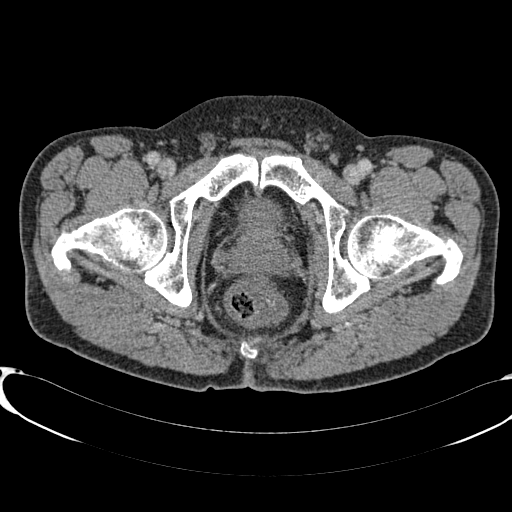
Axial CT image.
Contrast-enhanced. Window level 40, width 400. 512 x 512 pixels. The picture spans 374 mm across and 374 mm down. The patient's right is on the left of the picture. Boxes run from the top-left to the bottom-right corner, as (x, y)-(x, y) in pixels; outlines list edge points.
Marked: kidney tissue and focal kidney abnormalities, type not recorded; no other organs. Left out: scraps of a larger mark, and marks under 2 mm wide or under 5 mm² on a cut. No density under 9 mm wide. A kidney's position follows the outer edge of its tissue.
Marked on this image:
The slice lies below the level of the kidneys, by roughly 20 cm; no kidney tissue is cut.